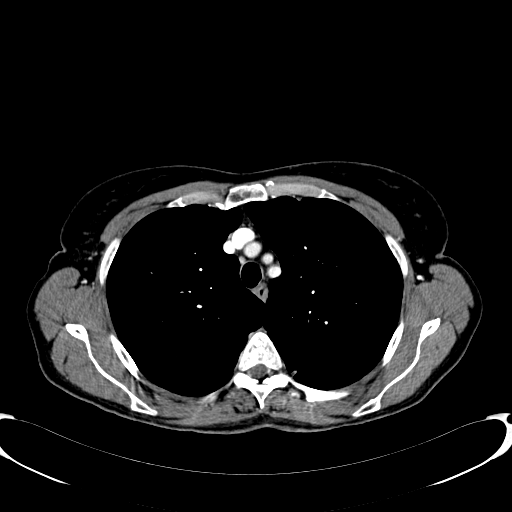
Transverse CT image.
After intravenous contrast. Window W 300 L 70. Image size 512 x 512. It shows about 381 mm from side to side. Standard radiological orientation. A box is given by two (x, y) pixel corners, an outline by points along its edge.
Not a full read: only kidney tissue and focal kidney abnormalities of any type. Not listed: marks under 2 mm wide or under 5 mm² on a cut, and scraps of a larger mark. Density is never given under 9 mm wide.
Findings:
No kidney is on this slice, which lies roughly 21 cm above the level of the kidneys.